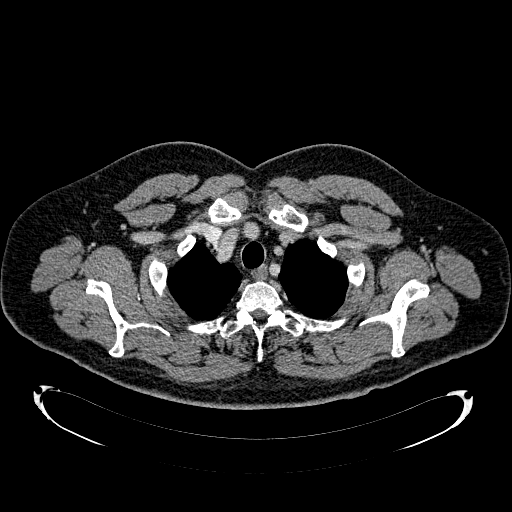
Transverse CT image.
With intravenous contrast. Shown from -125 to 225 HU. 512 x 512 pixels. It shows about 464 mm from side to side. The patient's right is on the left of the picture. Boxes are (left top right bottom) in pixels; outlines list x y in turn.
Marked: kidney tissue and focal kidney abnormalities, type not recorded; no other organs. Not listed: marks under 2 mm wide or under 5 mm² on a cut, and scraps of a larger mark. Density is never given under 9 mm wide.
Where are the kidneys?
No kidney is on this slice, which lies roughly 26 cm above the level of the kidneys.
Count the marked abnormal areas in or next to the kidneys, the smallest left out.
None.